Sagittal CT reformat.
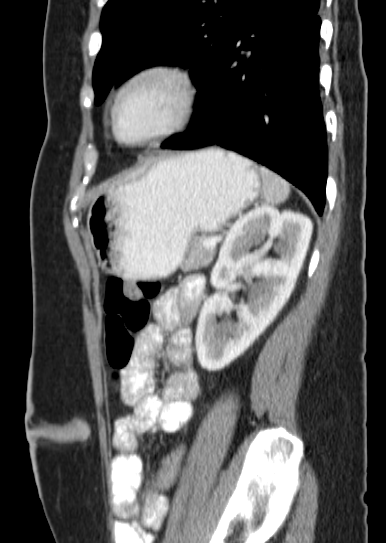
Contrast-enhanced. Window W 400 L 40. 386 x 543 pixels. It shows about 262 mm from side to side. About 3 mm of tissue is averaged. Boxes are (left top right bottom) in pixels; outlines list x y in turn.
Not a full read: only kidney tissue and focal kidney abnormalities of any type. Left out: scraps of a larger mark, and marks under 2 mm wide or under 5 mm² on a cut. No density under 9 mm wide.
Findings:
Left kidney tissue: outline (264 206 274 207 280 212 296 212 308 217 311 220 313 223 313 229 307 253 304 257 299 275 295 281 294 288 285 306 268 327 253 344 228 366 226 366 220 371 209 371 201 366 196 346 196 328 200 319 203 305 212 294 220 294 220 313 216 317 216 323 223 324 225 322 233 322 239 317 240 305 249 297 253 286 257 282 262 281 265 278 263 276 253 274 254 269 249 265 245 265 237 269 235 280 224 287 214 287 211 280 213 267 219 257 220 247 227 237 232 224 251 210).
No focal lesion is recorded in the left kidney on this cut.